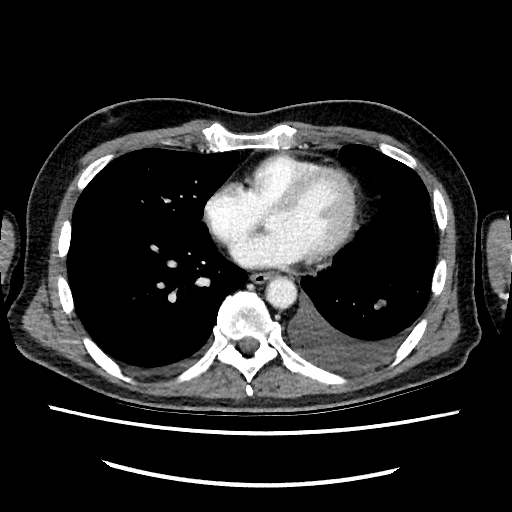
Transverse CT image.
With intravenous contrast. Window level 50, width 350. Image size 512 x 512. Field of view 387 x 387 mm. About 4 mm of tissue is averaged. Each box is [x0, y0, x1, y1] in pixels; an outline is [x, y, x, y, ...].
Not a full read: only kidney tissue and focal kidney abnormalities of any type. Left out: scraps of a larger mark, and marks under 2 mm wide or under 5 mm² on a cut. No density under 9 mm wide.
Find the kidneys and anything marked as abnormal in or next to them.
The slice lies above the level of the kidney, by about 10 cm; no kidney tissue is cut.